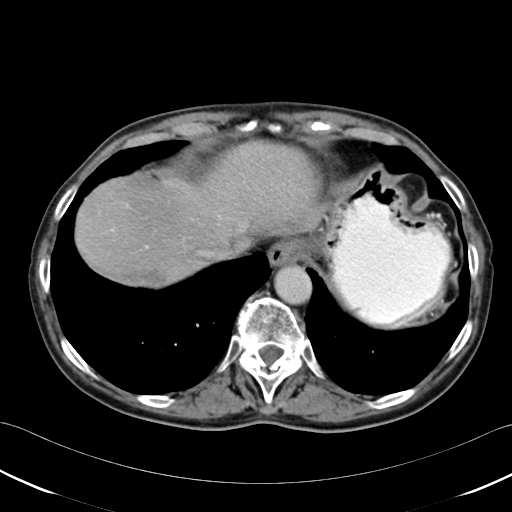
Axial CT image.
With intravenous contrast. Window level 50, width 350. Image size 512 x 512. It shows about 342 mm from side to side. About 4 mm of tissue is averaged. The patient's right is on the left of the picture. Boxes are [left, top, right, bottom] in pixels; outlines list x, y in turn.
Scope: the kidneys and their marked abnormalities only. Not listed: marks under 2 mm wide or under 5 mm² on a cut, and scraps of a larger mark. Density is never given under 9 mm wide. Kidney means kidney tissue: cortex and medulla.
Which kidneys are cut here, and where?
The slice lies above the level of the kidneys, by about 5 cm; no kidney tissue is cut.
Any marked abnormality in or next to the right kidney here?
No.
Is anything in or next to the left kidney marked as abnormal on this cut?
No.